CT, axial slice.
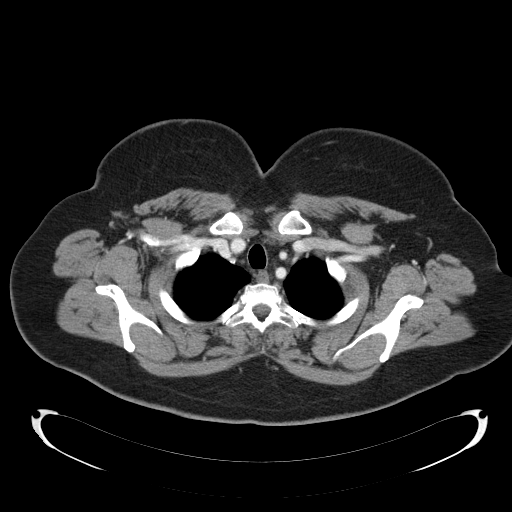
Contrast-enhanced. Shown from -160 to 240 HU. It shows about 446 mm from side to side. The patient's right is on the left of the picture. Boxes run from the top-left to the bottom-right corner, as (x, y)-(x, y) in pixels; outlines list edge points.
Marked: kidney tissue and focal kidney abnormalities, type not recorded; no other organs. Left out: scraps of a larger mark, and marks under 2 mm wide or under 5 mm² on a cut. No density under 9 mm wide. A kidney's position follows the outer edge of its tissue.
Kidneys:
No kidney is on this slice, which lies roughly 24 cm above the level of the kidneys.